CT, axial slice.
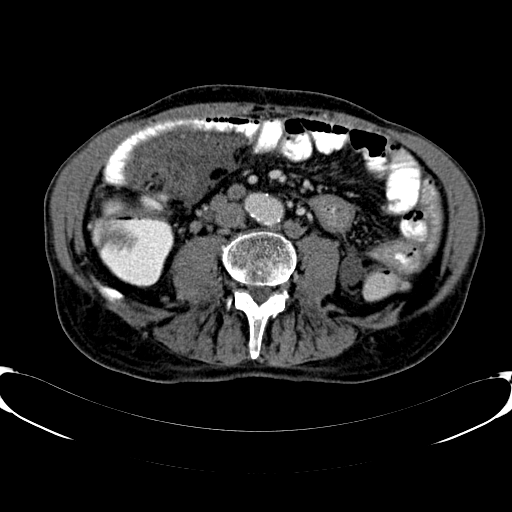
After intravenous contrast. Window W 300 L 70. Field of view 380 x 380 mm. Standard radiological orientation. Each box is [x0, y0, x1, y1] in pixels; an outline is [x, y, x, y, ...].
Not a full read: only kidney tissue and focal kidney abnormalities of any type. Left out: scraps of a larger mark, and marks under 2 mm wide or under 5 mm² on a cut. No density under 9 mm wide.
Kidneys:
No kidney is on this slice, which lies about 4 cm below the level of the kidneys.